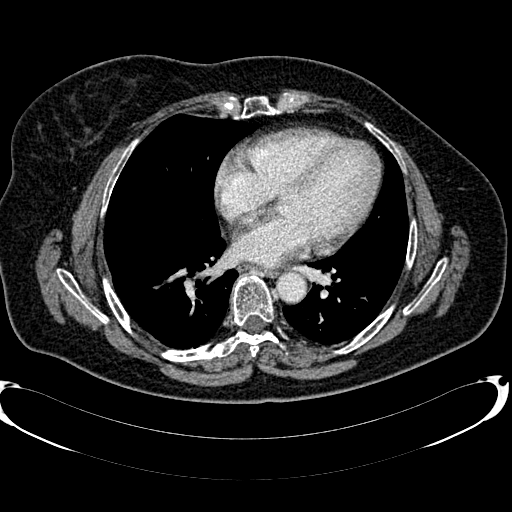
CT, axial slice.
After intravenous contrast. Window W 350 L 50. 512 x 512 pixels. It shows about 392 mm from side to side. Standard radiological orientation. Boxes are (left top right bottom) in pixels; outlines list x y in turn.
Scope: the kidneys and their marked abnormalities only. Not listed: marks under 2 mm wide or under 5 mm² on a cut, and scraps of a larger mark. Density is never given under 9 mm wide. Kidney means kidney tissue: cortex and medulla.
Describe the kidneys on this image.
This slice is about 10 cm above the level of the kidneys and shows no kidney.